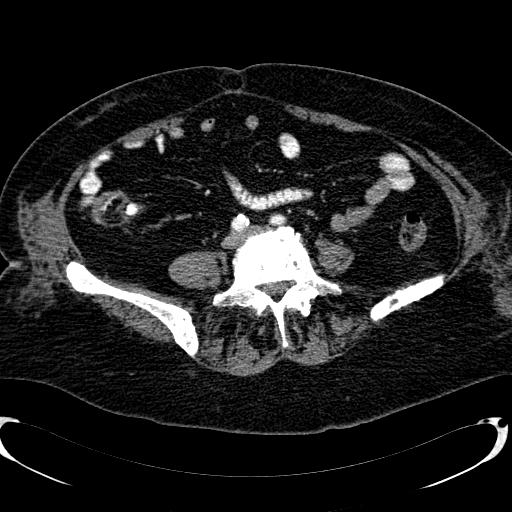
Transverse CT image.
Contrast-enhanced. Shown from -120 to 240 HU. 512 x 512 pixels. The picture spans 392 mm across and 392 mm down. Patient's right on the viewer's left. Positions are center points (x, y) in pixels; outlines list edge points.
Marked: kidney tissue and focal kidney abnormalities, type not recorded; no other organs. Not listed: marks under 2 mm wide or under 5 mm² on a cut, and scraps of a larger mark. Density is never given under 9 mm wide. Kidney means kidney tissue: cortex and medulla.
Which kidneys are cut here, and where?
This slice is about 5 cm below the level of the kidneys and shows no kidney.
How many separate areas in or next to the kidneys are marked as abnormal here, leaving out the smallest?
None.